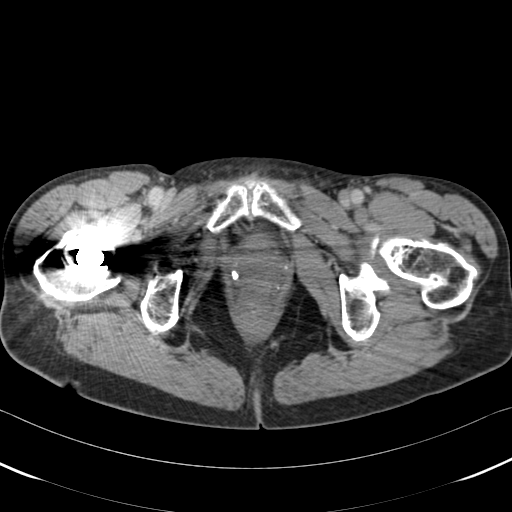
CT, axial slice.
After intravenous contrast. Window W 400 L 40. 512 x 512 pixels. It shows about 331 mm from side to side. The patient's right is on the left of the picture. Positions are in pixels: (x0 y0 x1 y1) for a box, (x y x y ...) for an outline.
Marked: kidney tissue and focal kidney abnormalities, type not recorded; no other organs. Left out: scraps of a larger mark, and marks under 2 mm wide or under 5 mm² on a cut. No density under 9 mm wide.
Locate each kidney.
The slice lies below the level of the kidneys, by about 13 cm; no kidney tissue is cut.
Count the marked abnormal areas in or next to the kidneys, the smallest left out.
None.